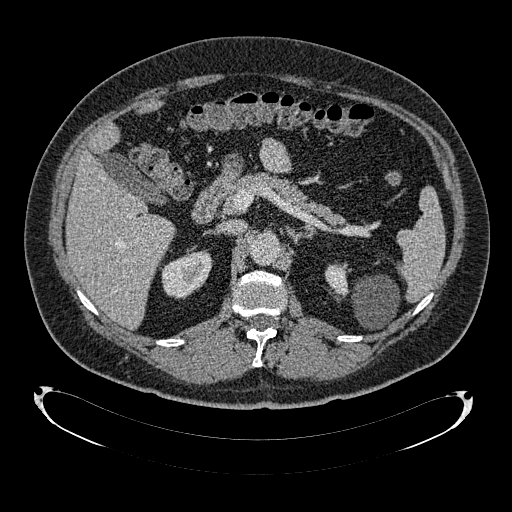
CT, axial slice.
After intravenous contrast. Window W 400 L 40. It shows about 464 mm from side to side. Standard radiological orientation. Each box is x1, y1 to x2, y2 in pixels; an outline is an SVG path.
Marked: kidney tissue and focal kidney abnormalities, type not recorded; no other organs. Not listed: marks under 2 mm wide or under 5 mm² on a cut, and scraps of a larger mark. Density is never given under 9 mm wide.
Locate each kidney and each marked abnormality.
Right kidney x1=160 y1=250 x2=213 y2=301, cut through its upper third. Left kidney x1=323 y1=262 x2=351 y2=297.
51 x 43 mm focal lesion of the left kidney, posterolateral part, outline M381 275L388 276L393 281L392 283L396 284L398 287L400 300L395 317L380 328L370 330L364 325L362 326L355 316L356 313L352 296L354 293L357 292L355 291V286L362 280Z; mean about 0 HU, near water density, lower than the kidney tissue beside it (about 55 HU).
The right kidney shows no marked focal lesion here.